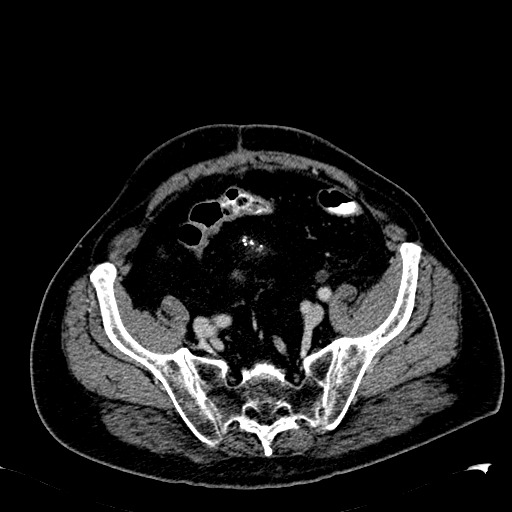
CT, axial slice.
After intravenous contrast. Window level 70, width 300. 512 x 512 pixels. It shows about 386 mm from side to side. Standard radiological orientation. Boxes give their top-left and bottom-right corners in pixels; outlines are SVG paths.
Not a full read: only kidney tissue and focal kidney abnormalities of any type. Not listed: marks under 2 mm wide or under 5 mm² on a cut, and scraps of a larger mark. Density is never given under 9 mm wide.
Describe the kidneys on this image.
This slice is about 6 cm below the level of the kidney and shows no kidney.